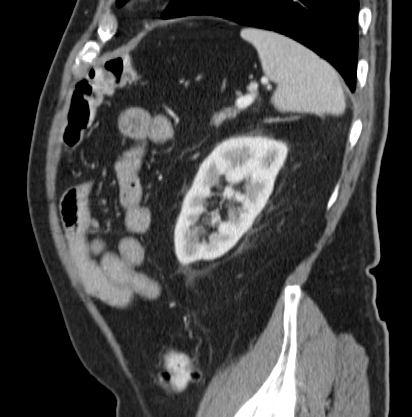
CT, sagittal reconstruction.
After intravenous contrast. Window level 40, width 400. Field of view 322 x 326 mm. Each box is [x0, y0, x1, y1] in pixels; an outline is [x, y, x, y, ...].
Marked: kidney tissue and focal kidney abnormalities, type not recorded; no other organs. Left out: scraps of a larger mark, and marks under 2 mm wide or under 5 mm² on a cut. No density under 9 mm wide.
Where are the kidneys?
The left renal parenchyma is at [172, 134, 289, 269].
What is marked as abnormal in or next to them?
No abnormality is recorded in the left kidney on this cut.